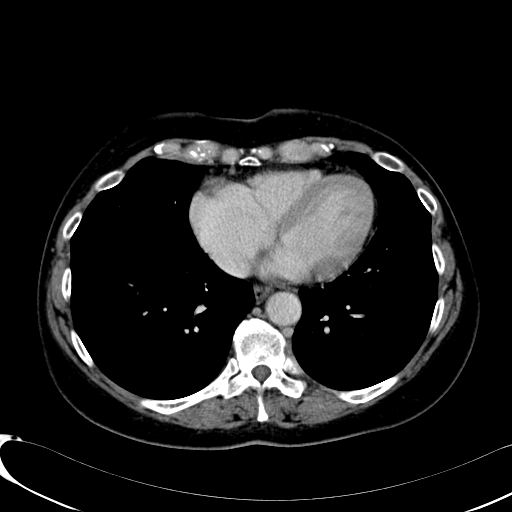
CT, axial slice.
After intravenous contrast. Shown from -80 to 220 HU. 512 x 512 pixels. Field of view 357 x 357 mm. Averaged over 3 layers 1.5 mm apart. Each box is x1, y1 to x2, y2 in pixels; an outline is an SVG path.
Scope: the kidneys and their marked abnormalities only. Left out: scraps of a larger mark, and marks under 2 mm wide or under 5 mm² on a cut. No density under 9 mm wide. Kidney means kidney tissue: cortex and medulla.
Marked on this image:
The slice lies above the level of the kidneys, by roughly 8 cm; no kidney tissue is cut.